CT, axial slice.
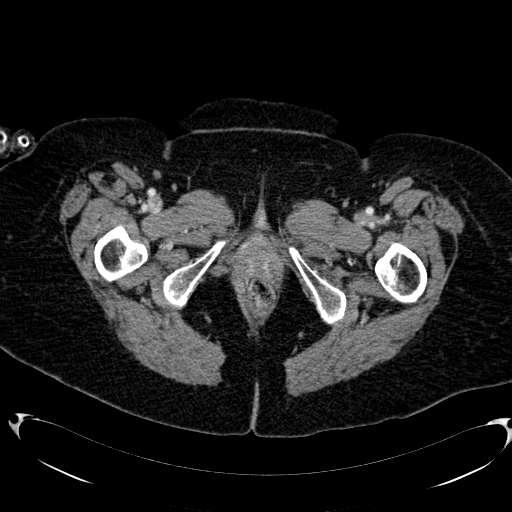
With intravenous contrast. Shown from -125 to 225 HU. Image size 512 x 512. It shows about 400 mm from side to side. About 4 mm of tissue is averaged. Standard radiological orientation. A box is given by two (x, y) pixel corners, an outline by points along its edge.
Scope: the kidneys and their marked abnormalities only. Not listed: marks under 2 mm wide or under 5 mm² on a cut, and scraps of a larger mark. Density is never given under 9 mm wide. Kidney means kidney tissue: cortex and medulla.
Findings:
No kidney is on this slice, which lies roughly 18 cm below the level of the kidneys.